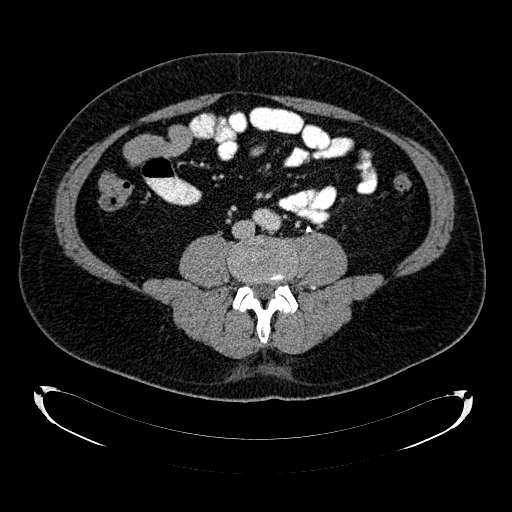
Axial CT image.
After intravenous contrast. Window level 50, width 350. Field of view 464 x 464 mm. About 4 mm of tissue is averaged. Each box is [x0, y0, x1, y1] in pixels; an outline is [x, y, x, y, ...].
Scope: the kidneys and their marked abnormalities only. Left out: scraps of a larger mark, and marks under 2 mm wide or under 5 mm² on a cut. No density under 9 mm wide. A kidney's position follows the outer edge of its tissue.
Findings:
This slice is less than 3 cm below the level of the kidneys and shows no kidney.